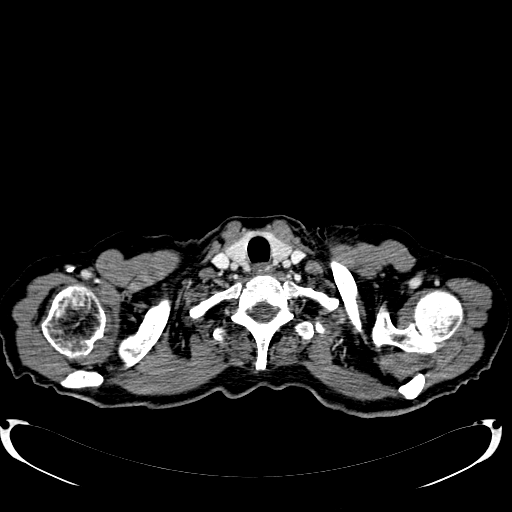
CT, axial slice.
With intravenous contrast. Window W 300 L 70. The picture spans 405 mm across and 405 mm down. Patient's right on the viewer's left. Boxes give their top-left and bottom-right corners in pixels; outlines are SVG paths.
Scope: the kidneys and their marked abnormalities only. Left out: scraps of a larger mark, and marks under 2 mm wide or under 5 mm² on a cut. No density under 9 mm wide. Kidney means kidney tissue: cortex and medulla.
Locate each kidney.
The slice lies above the level of the kidney, by roughly 30 cm; no kidney tissue is cut.
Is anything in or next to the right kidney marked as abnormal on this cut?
No.
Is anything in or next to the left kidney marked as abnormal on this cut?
No.